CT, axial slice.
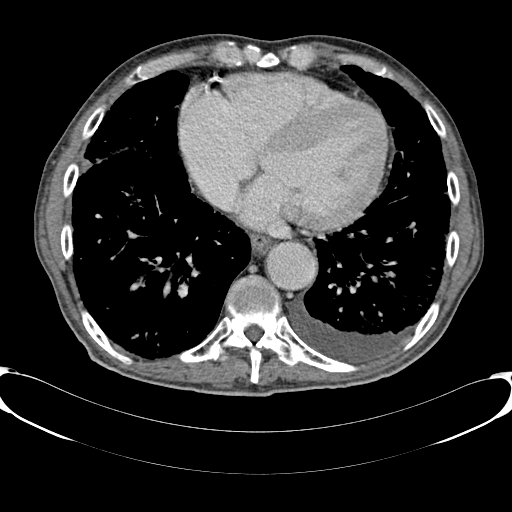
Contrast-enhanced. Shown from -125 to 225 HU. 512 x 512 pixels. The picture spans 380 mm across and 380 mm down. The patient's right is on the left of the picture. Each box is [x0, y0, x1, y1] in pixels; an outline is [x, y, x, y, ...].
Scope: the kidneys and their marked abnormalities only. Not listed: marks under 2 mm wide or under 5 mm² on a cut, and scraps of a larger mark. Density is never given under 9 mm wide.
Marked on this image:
The slice lies above the level of the kidneys, by about 6 cm; no kidney tissue is cut.